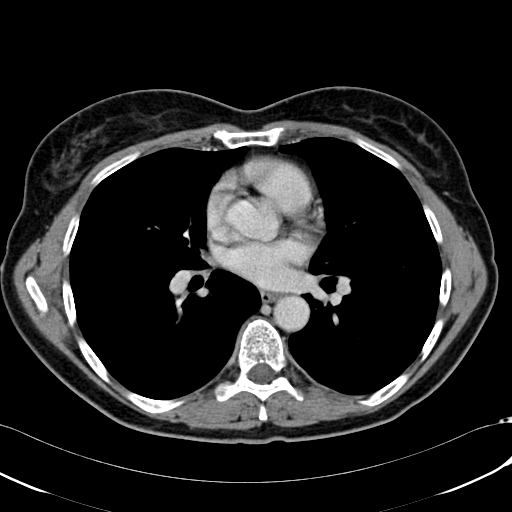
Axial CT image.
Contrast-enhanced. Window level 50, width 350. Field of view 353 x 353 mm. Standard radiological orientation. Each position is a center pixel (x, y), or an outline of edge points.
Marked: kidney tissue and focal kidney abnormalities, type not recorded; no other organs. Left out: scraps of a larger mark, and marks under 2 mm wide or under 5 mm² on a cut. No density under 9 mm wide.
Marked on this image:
No kidney is on this slice, which lies roughly 12 cm above the level of the kidneys.